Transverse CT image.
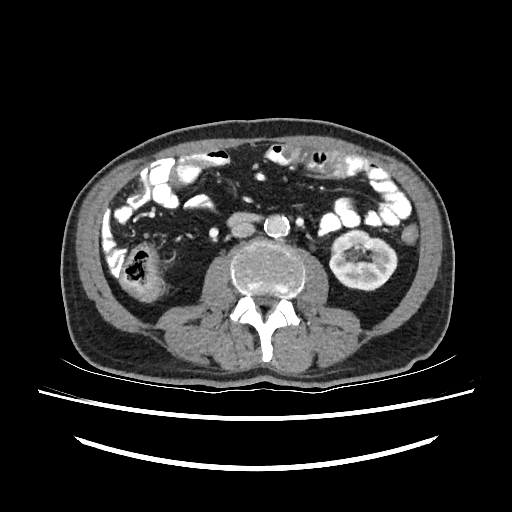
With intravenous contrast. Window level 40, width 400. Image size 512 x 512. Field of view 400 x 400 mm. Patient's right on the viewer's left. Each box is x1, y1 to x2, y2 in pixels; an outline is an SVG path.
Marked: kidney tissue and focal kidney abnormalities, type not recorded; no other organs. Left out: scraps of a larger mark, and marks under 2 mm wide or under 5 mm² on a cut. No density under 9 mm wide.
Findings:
This cut lies at the very end of the right kidney. The left renal parenchyma is at x1=327 y1=228 x2=399 y2=292.
The left kidney shows no marked lesion here.